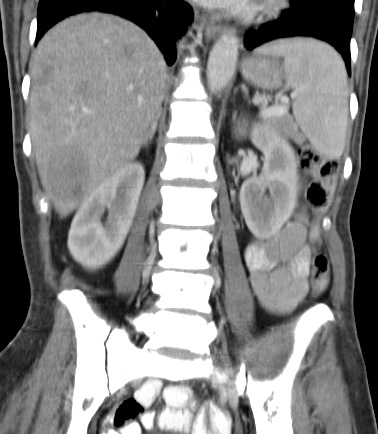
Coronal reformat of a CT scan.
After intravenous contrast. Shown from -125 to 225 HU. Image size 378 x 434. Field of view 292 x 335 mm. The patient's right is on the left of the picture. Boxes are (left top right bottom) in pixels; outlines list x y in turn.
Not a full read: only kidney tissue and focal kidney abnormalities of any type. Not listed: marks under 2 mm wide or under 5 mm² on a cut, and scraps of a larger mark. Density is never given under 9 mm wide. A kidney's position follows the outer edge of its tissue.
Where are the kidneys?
Right kidney (67 160 146 270). Left kidney tissue: (239 121 301 241).
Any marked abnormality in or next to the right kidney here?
No. No abnormality is recorded in the right kidney on this cut.
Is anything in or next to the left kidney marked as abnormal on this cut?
No. No focal abnormality is marked in the left kidney on this image.